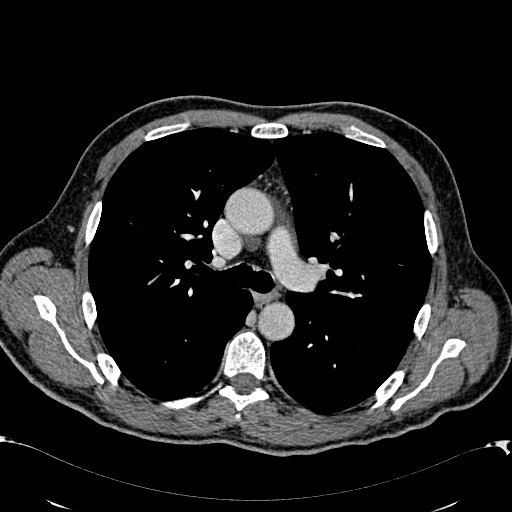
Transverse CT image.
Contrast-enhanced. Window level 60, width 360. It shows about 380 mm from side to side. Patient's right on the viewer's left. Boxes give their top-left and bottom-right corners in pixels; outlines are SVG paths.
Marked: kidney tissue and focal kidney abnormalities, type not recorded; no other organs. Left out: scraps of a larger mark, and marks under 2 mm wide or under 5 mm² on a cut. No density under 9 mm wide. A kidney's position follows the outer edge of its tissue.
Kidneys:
No kidney is on this slice, which lies about 15 cm above the level of the kidneys.